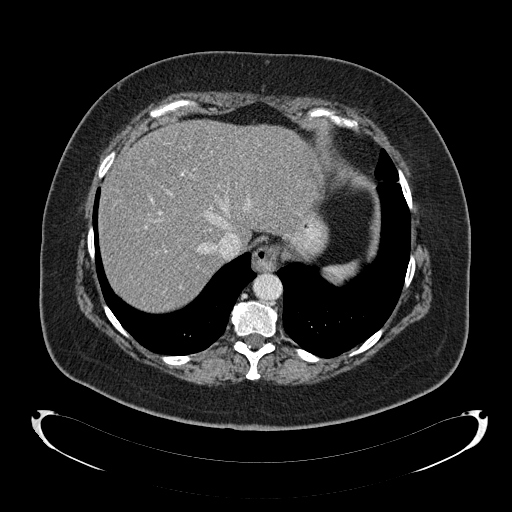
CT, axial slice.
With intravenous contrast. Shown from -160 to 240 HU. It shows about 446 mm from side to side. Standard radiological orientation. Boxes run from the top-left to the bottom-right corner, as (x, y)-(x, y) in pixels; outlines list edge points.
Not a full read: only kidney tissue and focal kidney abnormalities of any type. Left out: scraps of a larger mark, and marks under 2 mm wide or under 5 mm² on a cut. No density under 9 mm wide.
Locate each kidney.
This slice is about 6 cm above the level of the kidneys and shows no kidney.
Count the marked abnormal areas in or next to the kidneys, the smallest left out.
None.